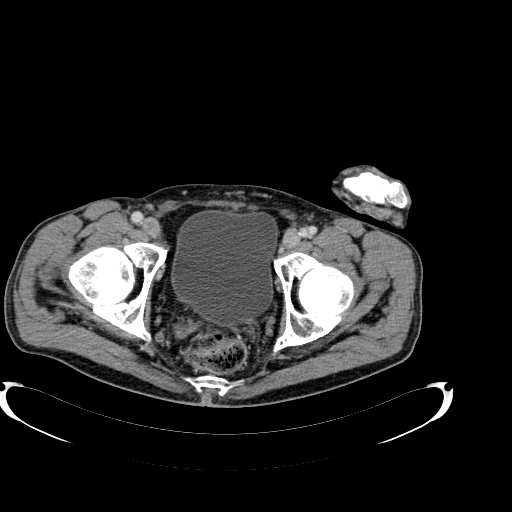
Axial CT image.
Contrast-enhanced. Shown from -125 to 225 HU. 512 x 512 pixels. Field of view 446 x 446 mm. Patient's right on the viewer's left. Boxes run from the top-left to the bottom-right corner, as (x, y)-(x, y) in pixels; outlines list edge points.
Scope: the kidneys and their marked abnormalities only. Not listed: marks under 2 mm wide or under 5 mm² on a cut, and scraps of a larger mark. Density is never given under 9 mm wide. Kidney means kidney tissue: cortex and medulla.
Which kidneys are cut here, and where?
This slice is roughly 15 cm below the level of the kidneys and shows no kidney.
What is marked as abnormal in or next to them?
None.